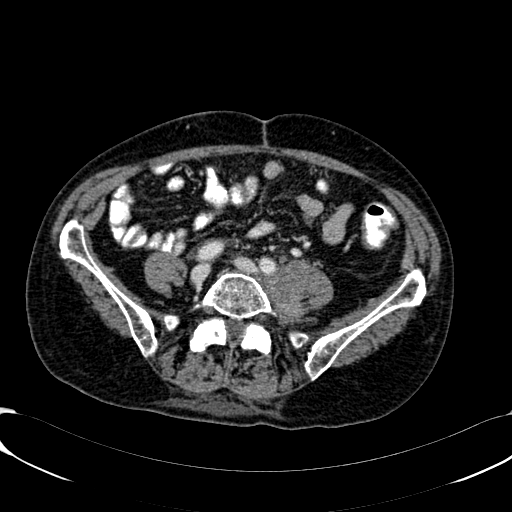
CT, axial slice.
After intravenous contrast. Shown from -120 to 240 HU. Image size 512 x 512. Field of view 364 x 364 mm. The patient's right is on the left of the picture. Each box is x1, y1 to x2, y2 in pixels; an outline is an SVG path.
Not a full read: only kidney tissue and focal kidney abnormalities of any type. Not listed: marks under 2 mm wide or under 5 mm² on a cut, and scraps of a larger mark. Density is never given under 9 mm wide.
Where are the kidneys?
This slice is roughly 3 cm below the level of the kidneys and shows no kidney.
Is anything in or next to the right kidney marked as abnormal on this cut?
No.
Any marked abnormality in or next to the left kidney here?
No.